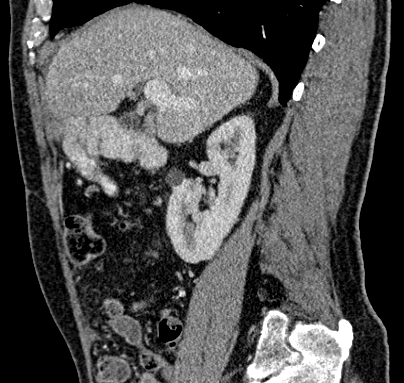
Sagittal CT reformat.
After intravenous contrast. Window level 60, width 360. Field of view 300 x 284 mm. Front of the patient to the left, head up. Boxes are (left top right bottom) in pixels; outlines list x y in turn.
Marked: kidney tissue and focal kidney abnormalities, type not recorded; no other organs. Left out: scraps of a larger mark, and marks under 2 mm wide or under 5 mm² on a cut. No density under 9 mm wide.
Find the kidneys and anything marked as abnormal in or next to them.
Right kidney tissue: outline (243 115 252 118 254 121 254 128 256 133 255 162 250 187 247 193 247 199 245 201 244 206 238 213 237 219 233 227 222 241 214 257 207 261 198 263 185 262 179 257 174 250 166 229 167 207 170 197 172 195 173 186 178 186 184 179 187 180 187 185 190 190 198 197 198 207 188 212 192 217 198 217 198 221 196 222 199 225 202 222 201 216 204 212 211 209 214 206 214 200 219 186 218 175 213 167 211 160 207 157 207 140 215 129 220 125 228 122 231 118 235 116).
15 x 13 mm focal lesion of the right kidney, anterior interpolar region, at (163 167 185 187); about 15 HU inside, close to water in density, hypodense to the adjacent parenchyma (140 HU).